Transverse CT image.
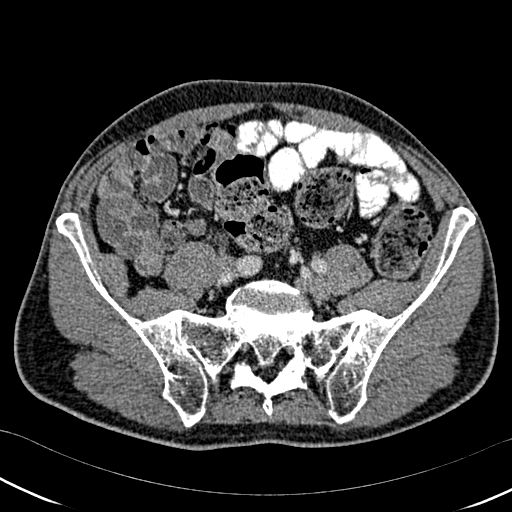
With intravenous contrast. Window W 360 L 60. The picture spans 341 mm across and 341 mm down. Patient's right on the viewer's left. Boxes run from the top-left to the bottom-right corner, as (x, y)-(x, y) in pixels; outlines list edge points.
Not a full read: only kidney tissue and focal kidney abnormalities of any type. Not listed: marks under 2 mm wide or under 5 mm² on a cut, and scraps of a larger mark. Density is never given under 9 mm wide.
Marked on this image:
No kidney is on this slice, which lies about 8 cm below the level of the kidneys.